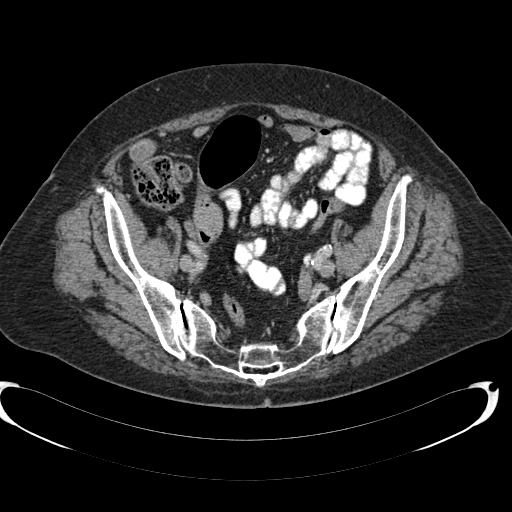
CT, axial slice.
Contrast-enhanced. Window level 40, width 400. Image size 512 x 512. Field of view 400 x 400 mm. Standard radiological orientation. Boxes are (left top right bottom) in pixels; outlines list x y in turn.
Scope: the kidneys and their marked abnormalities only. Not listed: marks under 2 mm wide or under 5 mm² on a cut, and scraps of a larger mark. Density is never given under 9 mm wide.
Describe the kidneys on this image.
No kidney is on this slice, which lies about 7 cm below the level of the kidneys.